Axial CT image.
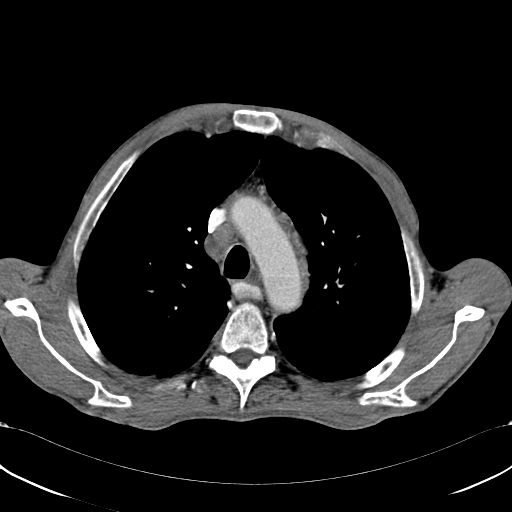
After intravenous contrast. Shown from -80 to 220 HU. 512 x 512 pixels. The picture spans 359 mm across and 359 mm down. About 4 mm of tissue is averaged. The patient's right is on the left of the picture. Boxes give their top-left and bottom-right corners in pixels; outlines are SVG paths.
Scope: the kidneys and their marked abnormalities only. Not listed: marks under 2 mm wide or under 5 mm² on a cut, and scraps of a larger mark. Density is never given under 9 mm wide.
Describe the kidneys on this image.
This slice is roughly 24 cm above the level of the kidney and shows no kidney.